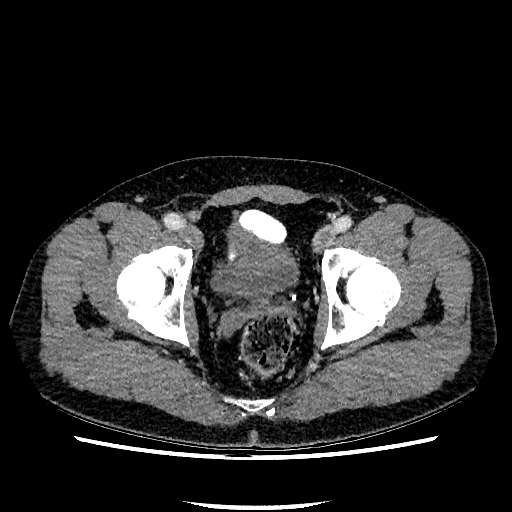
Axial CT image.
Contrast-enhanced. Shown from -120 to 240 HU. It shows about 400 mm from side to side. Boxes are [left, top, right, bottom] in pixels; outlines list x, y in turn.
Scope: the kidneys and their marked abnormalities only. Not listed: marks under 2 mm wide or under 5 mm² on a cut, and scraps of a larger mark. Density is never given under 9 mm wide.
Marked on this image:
No kidney is on this slice, which lies roughly 18 cm below the level of the kidneys.